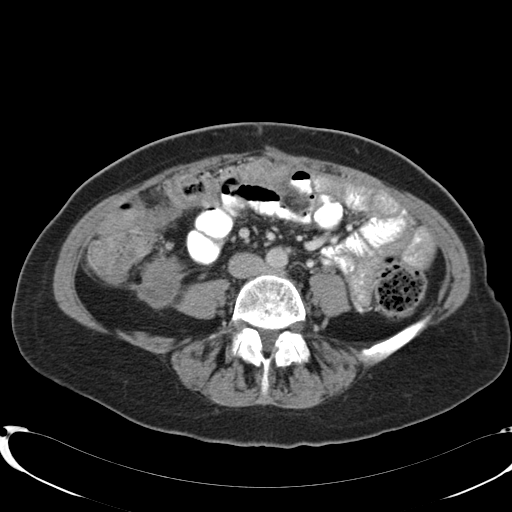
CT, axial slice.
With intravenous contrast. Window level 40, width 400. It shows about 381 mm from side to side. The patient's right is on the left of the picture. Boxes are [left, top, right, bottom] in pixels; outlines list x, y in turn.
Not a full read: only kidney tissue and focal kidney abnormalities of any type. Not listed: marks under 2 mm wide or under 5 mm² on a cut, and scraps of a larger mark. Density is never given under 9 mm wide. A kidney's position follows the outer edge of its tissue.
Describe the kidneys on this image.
No kidney is on this slice, which lies less than 3 cm below the level of the kidneys.